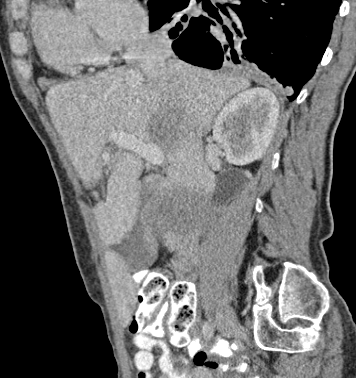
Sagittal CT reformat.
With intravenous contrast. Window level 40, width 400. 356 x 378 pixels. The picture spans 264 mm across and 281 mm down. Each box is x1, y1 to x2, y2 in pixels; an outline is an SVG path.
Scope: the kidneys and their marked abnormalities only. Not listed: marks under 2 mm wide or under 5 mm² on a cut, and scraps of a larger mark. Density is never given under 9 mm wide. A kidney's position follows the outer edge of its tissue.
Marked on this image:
Right kidney tissue: outline M258 86H265L268 89L274 91L278 96L279 103L281 105V115L279 118L278 128L275 131L274 139L270 149L256 162H234L227 160L220 147L216 144L213 139L214 122L225 105L243 92Z.
No lesion is recorded in the right kidney on this cut.